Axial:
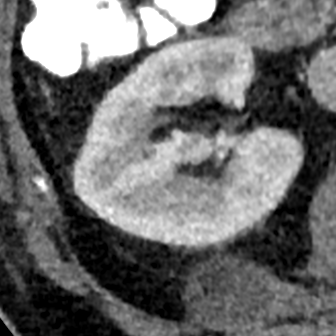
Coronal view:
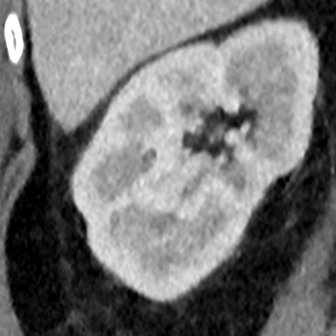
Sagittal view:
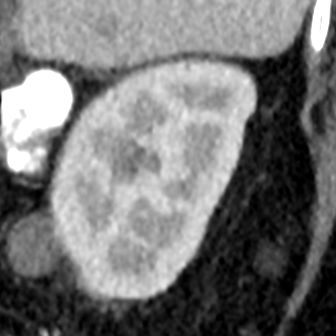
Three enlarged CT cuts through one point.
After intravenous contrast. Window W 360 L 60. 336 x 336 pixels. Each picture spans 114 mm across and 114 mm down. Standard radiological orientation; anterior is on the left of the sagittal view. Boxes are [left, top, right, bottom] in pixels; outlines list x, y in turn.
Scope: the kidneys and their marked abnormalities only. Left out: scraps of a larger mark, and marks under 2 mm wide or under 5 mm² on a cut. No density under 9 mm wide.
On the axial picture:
Right kidney [71, 34, 305, 252], cut through its middle third.
Focal lesion of the right kidney, lateral part, 5 x 3 mm, at [139, 147, 158, 161].
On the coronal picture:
Right kidney tissue: [69, 18, 322, 305].
5 x 3 mm focal lesion of the right kidney, lateral middle third, at [141, 149, 158, 166].
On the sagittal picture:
Right kidney tissue: outline [172, 62, 217, 62, 235, 66, 248, 74, 253, 80, 255, 86, 255, 107, 251, 113, 244, 134, 235, 173, 210, 216, 199, 248, 175, 280, 163, 292, 153, 296, 124, 301, 104, 300, 90, 294, 83, 286, 76, 268, 65, 254, 62, 243, 56, 235, 54, 224, 48, 216, 51, 209, 51, 193, 54, 187, 57, 169, 70, 133, 84, 109, 109, 88, 125, 78, 158, 65].
The right kidney has a focal lesion of 22 x 18 mm, anterior lower third, at [7, 213, 65, 280]. Focal lesion of the right kidney, at [149, 152, 161, 167]; smaller than 5 mm in this plane.
Axial [139, 147, 158, 161], coronal [141, 149, 158, 166] and sagittal [149, 152, 161, 167] show the same focal lesion: right kidney, lateral middle third, 5 x 3 x 4 mm (transverse x AP x craniocaudal).